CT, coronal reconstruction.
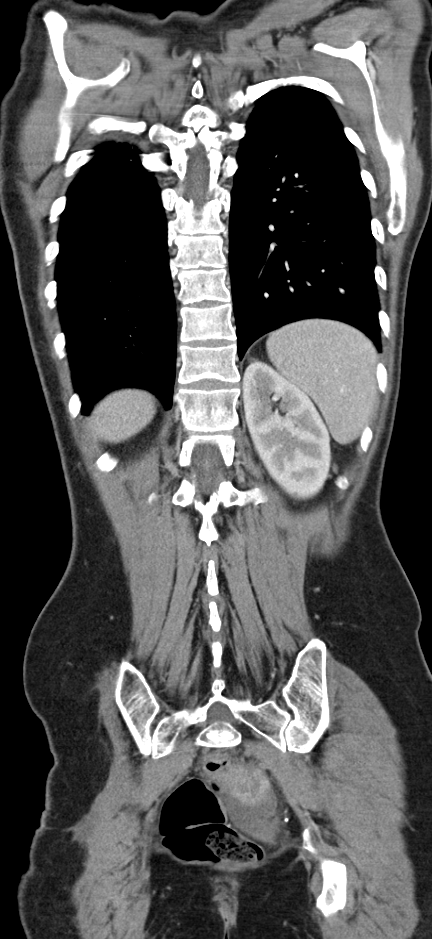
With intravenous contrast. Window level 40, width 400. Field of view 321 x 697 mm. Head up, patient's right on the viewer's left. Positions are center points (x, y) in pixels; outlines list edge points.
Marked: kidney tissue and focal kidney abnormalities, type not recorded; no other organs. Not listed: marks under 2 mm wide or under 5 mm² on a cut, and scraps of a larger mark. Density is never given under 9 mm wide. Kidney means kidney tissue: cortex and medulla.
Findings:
The right kidney is not seen on this cut. Left kidney tissue: outline (255, 360) (268, 364) (282, 377) (288, 380) (290, 383) (304, 393) (311, 400) (319, 412) (329, 431) (331, 454) (330, 472) (322, 488) (318, 493) (313, 496) (296, 497) (285, 491) (270, 475) (253, 444) (244, 411) (243, 377) (246, 368) (251, 362).
The left kidney shows no marked focal lesion here.